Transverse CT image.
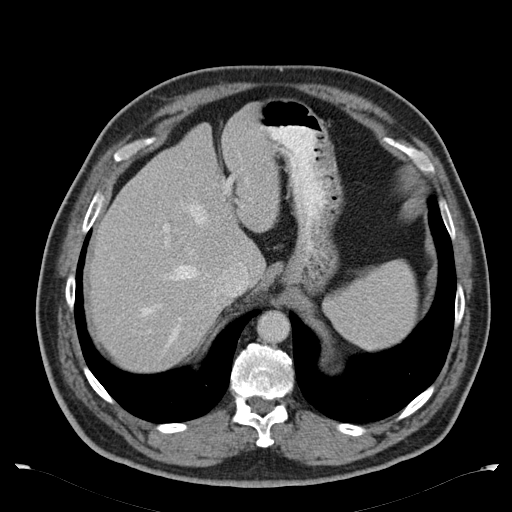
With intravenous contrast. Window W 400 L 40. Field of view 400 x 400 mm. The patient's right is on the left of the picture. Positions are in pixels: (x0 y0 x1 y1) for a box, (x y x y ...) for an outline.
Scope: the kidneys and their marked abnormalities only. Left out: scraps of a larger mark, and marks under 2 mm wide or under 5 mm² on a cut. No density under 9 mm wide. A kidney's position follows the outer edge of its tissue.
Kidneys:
No kidney is on this slice, which lies less than 3 cm above the level of the kidneys.